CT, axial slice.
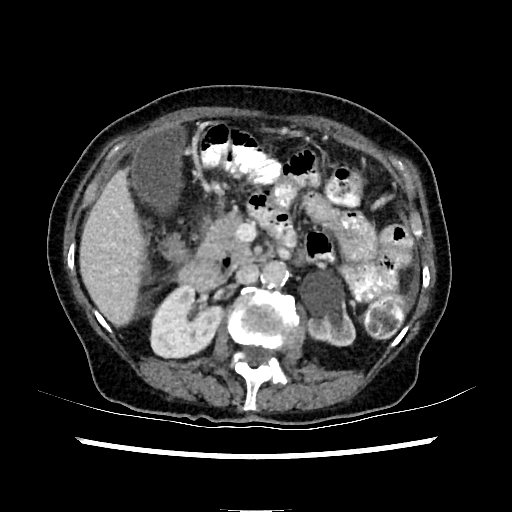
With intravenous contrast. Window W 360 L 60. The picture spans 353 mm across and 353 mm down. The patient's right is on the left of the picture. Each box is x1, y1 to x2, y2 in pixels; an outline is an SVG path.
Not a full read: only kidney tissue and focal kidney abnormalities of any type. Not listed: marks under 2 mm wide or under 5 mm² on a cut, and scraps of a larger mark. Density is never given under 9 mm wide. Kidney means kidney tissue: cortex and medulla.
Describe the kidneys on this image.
Right kidney tissue: x1=149 y1=283 x2=225 y2=360, at the level of its mid portion. The left renal parenchyma is at x1=308 y1=306 x2=357 y2=348, at the level of its mid portion.
No lesion is recorded in either kidney on this cut.